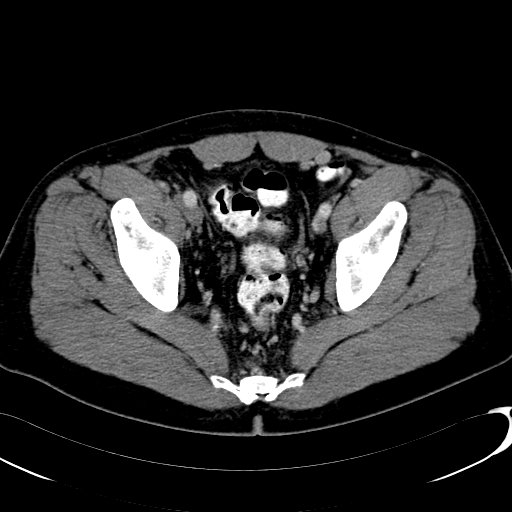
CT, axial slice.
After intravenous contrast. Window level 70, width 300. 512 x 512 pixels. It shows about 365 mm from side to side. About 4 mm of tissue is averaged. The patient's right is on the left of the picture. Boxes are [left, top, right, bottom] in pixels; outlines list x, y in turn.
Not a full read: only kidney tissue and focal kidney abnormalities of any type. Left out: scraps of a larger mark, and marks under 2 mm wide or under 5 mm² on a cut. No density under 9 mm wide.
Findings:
The slice lies below the level of the kidneys, by about 15 cm; no kidney tissue is cut.